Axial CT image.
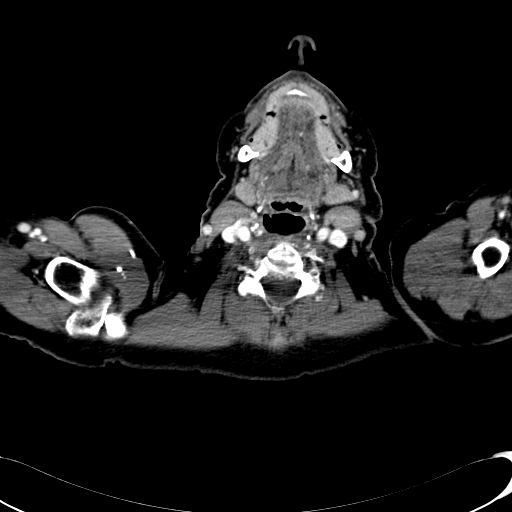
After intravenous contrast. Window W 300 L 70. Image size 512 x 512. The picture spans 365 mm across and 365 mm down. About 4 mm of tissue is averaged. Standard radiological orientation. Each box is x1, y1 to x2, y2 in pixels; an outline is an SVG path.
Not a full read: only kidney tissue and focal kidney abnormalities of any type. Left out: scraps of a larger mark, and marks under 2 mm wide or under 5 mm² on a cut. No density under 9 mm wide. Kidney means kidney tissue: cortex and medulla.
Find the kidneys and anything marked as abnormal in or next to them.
No kidney is on this slice, which lies roughly 27 cm above the level of the kidneys.